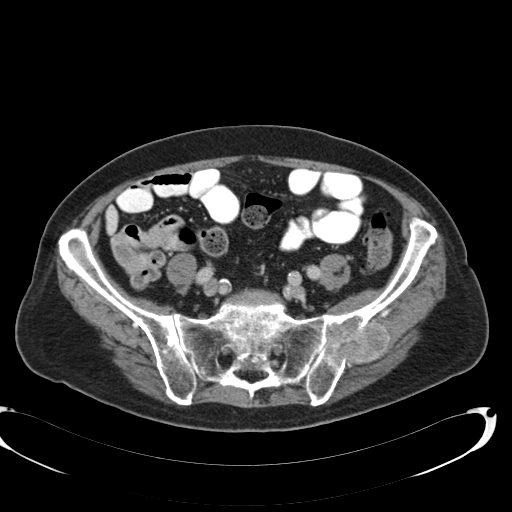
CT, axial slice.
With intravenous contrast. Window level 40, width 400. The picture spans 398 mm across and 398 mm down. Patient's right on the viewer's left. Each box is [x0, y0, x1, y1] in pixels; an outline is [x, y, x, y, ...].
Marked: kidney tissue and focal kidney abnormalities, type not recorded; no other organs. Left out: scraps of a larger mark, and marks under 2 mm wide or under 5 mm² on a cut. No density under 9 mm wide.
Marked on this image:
No kidney is on this slice, which lies about 9 cm below the level of the kidneys.